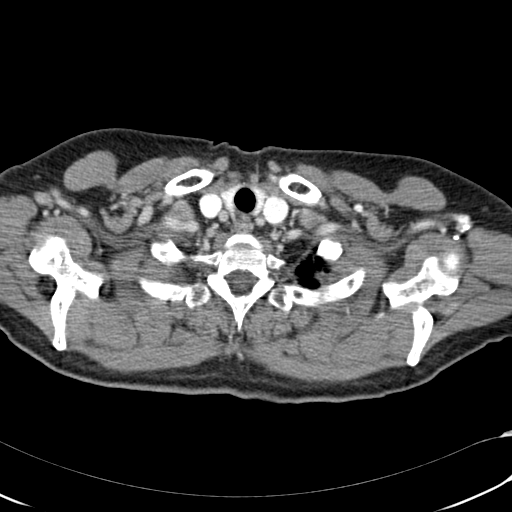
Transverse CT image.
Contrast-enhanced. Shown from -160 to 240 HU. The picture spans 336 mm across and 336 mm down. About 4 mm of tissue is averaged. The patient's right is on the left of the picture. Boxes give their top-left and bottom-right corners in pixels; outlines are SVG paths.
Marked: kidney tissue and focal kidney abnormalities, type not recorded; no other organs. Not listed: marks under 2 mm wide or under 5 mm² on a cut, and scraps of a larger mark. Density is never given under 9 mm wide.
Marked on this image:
No kidney is on this slice, which lies about 25 cm above the level of the kidneys.